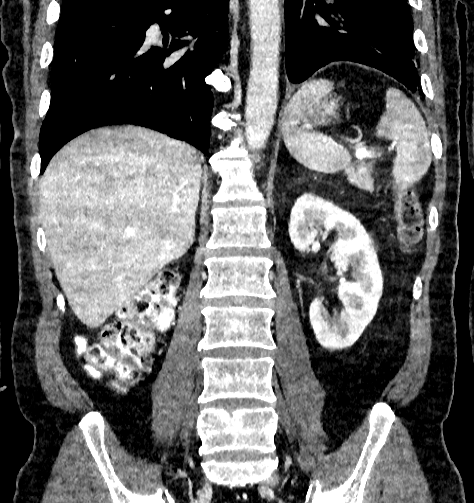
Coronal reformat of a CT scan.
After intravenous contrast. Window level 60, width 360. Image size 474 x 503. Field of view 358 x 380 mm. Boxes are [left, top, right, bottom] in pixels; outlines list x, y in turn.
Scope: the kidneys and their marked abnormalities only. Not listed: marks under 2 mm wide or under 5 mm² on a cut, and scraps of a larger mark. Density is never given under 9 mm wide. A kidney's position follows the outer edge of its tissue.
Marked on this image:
There is no right kidney. Left kidney [286, 192, 384, 353].
The left kidney has a focal abnormality of 10 x 6 mm, lateral part, at [367, 236, 380, 251].